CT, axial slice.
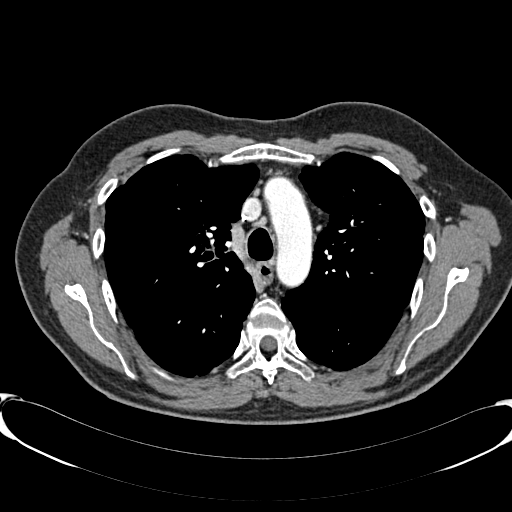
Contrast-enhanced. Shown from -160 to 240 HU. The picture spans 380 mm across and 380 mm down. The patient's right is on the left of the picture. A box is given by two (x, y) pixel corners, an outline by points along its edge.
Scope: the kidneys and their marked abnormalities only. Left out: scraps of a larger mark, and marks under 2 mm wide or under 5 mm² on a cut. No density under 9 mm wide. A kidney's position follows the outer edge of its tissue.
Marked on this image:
This slice is about 22 cm above the level of the kidneys and shows no kidney.